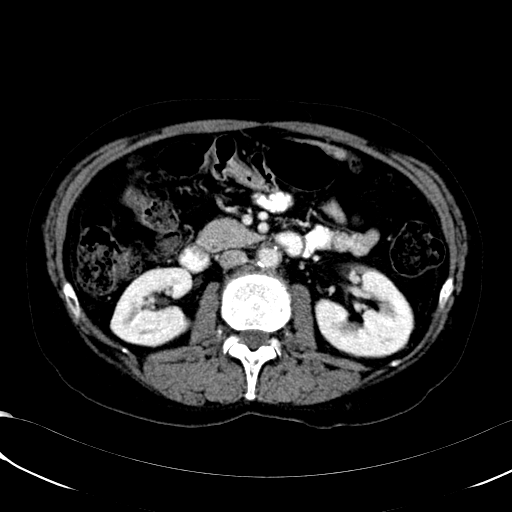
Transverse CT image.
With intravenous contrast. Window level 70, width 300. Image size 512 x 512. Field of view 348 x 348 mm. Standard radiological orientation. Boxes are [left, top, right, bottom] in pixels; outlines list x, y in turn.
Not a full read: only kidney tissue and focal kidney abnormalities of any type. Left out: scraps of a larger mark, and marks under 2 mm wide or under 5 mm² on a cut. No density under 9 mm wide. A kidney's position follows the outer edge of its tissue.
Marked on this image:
The right renal parenchyma is at [108, 266, 194, 348]. The left renal parenchyma is at [314, 268, 415, 358], cut through its mid portion.
No focal abnormality is marked in either kidney on this image.